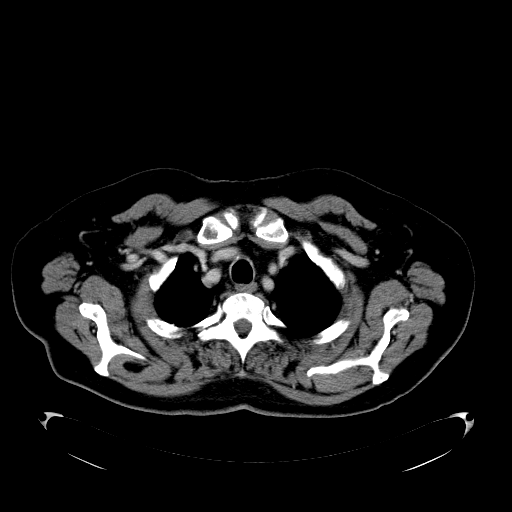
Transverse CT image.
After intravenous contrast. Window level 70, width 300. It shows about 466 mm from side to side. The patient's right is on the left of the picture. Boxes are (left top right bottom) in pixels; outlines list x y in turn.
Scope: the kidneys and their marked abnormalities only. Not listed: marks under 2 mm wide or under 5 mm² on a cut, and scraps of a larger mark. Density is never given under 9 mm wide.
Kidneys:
The slice lies above the level of the kidneys, by roughly 28 cm; no kidney tissue is cut.